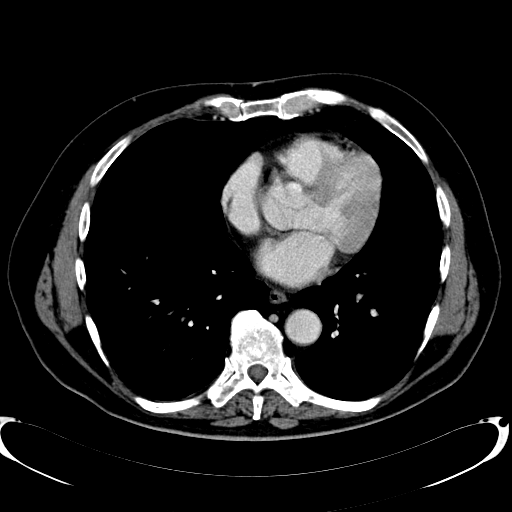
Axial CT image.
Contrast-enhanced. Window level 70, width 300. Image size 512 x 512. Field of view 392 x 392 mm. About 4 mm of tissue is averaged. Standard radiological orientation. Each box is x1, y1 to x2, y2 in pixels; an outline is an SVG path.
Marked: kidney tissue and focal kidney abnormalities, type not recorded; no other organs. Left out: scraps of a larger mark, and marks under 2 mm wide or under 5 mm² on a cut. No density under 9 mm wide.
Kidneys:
The slice lies above the level of the kidneys, by roughly 10 cm; no kidney tissue is cut.